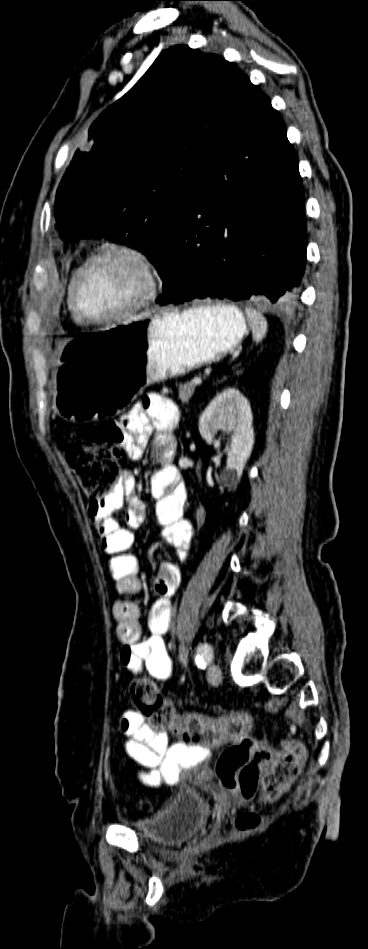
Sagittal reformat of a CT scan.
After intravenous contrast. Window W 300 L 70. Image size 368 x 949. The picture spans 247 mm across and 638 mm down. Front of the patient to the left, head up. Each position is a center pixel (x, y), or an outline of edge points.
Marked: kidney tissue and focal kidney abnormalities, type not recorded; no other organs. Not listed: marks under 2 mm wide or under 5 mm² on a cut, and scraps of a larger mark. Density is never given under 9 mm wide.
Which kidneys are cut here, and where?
Left kidney tissue: outline (228, 388) (235, 388) (240, 391) (241, 394) (249, 402) (250, 409) (252, 411) (253, 447) (241, 476) (234, 469) (225, 469) (228, 461) (228, 439) (224, 435) (221, 435) (217, 439) (216, 444) (212, 446) (207, 444) (206, 441) (200, 435) (200, 418) (204, 411) (211, 400) (218, 395) (220, 391) (224, 391).
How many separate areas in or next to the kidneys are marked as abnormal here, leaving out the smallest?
One.
The left kidney has a focal abnormality of 16 x 14 mm, outline (224, 469) (236, 469) (238, 474) (241, 476) (240, 482) (237, 484) (237, 487) (234, 491) (228, 491) (227, 487) (222, 486) (221, 472); mean about 10 HU, near water density.